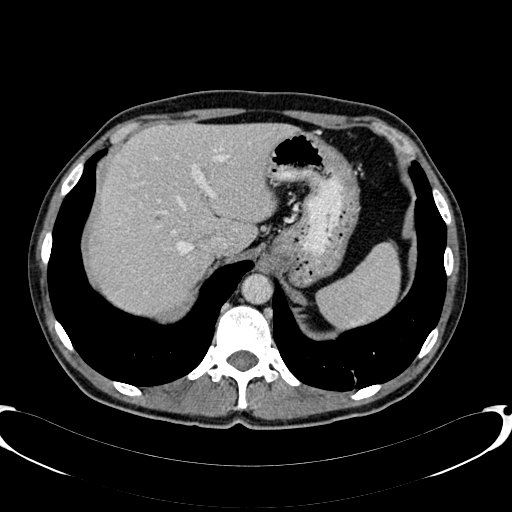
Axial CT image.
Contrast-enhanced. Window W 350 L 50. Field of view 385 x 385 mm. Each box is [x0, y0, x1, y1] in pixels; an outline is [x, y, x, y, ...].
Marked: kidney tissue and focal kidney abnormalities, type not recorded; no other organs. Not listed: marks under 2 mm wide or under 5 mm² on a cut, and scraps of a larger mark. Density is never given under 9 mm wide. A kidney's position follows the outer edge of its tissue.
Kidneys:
No kidney is on this slice, which lies about 3 cm above the level of the kidneys.